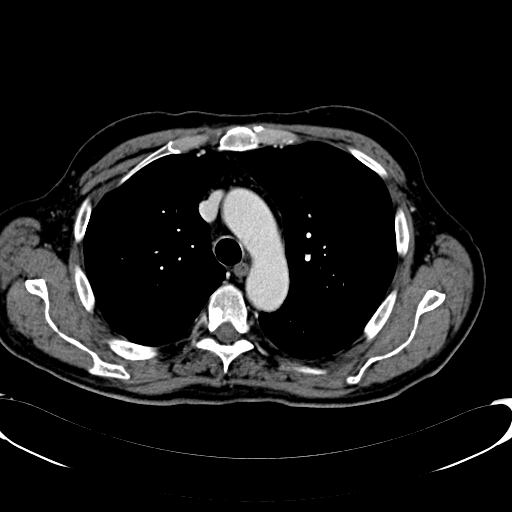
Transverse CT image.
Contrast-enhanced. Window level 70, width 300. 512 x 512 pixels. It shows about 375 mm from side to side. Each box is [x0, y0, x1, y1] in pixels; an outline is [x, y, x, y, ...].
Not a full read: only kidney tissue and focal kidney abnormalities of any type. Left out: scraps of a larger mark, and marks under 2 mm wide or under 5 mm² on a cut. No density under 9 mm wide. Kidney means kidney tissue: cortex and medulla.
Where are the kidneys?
No kidney is on this slice, which lies roughly 20 cm above the level of the kidneys.
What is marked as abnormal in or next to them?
None.